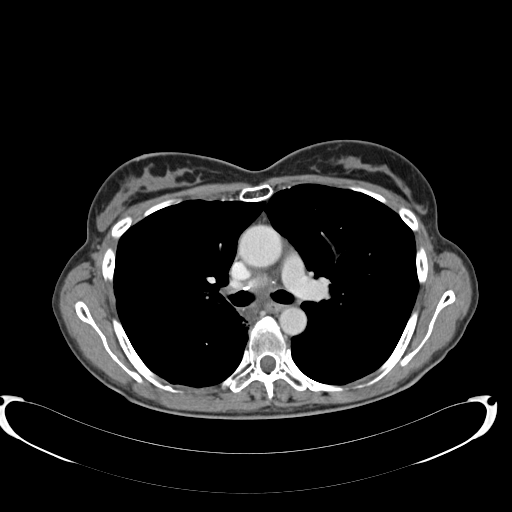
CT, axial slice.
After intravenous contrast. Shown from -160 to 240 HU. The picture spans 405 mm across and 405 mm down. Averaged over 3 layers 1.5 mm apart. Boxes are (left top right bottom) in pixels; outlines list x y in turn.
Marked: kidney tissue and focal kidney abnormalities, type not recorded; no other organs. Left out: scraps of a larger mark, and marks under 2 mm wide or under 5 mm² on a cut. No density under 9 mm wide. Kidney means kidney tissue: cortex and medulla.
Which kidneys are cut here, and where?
No kidney is on this slice, which lies roughly 16 cm above the level of the kidney.
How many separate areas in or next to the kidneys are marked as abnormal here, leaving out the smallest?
None.